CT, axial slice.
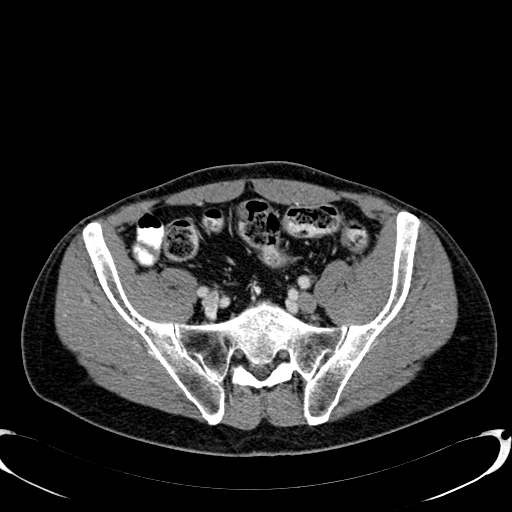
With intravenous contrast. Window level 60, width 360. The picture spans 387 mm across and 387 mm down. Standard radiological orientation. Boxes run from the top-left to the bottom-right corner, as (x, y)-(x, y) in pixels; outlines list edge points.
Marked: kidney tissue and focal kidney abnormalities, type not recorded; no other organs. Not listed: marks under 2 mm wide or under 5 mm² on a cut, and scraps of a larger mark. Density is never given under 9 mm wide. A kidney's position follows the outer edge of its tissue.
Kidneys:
No kidney is on this slice, which lies about 13 cm below the level of the kidney.